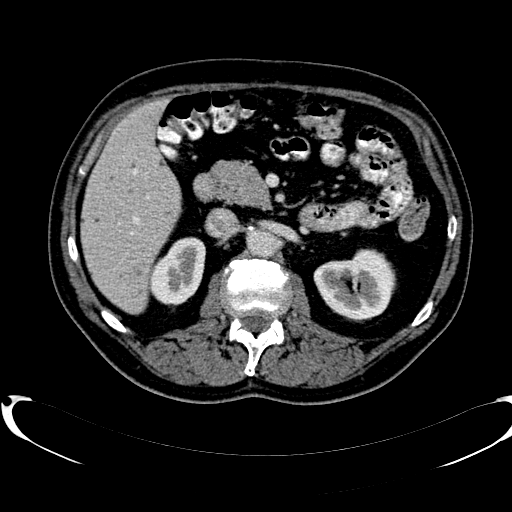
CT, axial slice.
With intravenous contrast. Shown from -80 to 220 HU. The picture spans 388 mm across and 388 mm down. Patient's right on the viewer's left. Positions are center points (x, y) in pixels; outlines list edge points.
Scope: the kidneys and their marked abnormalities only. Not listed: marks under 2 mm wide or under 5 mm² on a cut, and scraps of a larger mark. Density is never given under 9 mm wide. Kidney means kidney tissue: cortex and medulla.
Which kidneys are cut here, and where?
Right kidney tissue: outline (191, 238) (202, 241) (206, 248) (205, 268) (201, 284) (198, 286) (193, 296) (191, 296) (181, 304) (166, 304) (165, 302) (158, 300) (153, 292) (152, 285) (150, 284) (150, 278) (152, 277) (154, 267) (156, 266) (158, 261) (166, 255) (169, 249) (177, 241), at the level of its upper pole. Left kidney tissue: outline (362, 249) (376, 251) (384, 256) (384, 258) (391, 265) (393, 272) (395, 273) (395, 288) (392, 291) (391, 298) (389, 299) (388, 305) (383, 313) (376, 315) (372, 318) (357, 320) (344, 317) (343, 315) (336, 313) (326, 304) (321, 294) (319, 293) (317, 285) (314, 283) (313, 274) (321, 265) (329, 263) (330, 261) (349, 261) (353, 259) (356, 253) (361, 251), cut through its upper pole.
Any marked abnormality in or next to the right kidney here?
No. The right kidney shows no marked focal lesion here.
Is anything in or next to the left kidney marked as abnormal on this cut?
No. No focal lesion is recorded in the left kidney on this cut.